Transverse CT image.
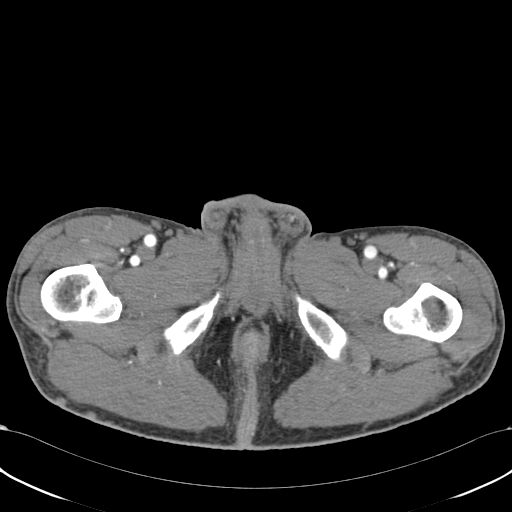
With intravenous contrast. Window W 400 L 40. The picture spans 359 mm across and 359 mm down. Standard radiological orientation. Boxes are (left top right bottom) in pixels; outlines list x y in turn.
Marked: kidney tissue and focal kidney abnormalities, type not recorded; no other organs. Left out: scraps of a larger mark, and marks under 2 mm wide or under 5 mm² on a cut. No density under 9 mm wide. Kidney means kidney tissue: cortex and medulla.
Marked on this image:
This slice is roughly 22 cm below the level of the kidney and shows no kidney.